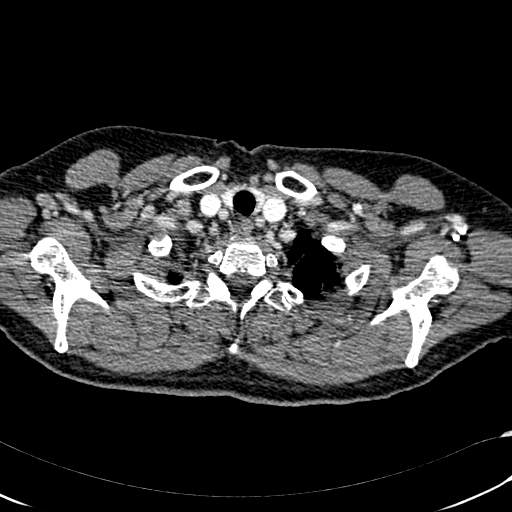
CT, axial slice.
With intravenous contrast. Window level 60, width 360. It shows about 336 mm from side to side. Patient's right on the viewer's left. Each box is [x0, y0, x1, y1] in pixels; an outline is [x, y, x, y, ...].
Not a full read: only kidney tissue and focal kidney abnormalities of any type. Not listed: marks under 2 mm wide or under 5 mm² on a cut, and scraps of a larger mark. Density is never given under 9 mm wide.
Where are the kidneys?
No kidney is on this slice, which lies roughly 25 cm above the level of the kidneys.
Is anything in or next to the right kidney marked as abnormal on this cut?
No.
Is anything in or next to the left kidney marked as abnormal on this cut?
No.